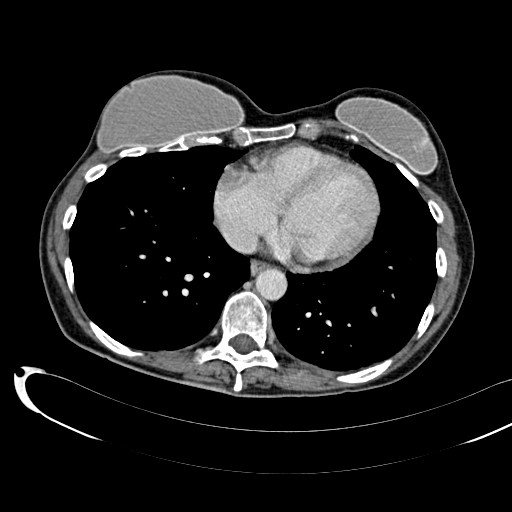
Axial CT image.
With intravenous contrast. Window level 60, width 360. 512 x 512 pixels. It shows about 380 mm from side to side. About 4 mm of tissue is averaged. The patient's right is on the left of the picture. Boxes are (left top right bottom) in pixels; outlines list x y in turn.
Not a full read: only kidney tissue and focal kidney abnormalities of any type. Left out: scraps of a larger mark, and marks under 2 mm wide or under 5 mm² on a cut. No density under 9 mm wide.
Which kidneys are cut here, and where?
This slice is about 6 cm above the level of the kidneys and shows no kidney.
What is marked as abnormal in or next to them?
None.